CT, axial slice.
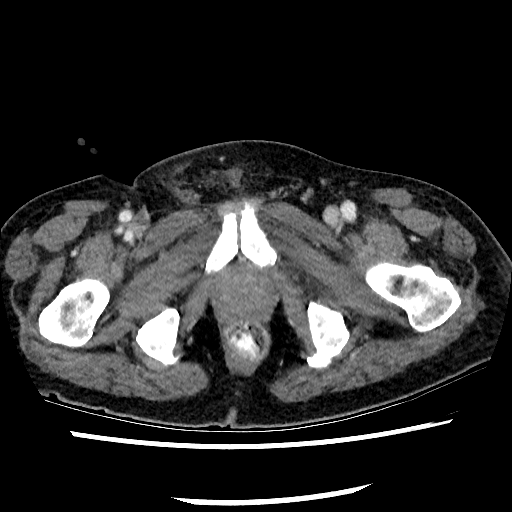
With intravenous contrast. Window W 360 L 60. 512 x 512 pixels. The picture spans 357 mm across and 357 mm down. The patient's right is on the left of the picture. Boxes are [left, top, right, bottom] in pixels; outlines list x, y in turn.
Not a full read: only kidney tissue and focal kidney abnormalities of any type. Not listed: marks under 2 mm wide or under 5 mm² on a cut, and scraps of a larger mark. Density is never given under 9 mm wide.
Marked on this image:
The slice lies below the level of the kidneys, by roughly 14 cm; no kidney tissue is cut.